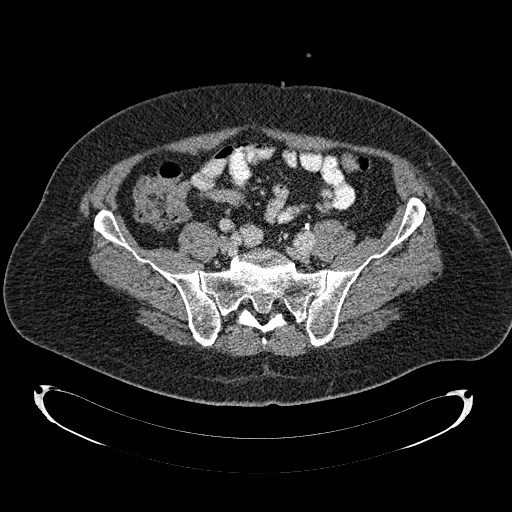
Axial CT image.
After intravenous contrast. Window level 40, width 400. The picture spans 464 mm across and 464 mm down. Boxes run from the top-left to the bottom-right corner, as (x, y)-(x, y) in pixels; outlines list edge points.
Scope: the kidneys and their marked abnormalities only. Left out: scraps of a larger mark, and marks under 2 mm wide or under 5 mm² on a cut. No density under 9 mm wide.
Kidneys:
This slice is about 9 cm below the level of the kidneys and shows no kidney.